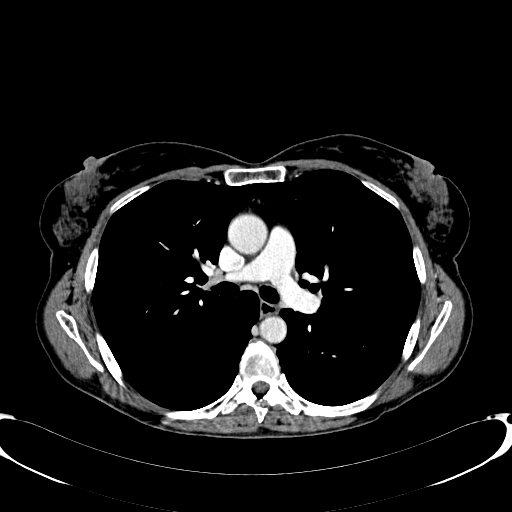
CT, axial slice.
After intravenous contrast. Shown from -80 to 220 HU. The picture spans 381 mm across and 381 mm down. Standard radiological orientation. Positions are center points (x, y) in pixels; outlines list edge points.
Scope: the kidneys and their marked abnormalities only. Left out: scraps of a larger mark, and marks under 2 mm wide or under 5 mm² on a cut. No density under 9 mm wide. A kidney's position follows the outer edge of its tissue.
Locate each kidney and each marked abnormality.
This slice is about 15 cm above the level of the kidneys and shows no kidney.